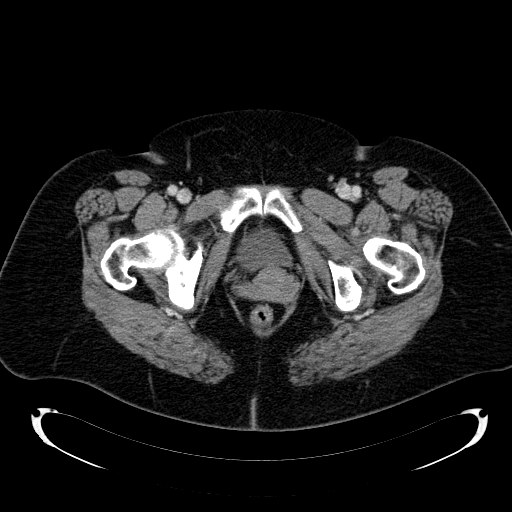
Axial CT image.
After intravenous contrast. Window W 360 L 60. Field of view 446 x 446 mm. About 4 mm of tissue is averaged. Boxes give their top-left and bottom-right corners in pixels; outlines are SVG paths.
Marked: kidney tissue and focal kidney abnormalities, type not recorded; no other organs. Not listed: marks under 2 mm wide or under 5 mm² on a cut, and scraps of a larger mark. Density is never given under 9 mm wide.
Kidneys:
This slice is about 17 cm below the level of the kidneys and shows no kidney.